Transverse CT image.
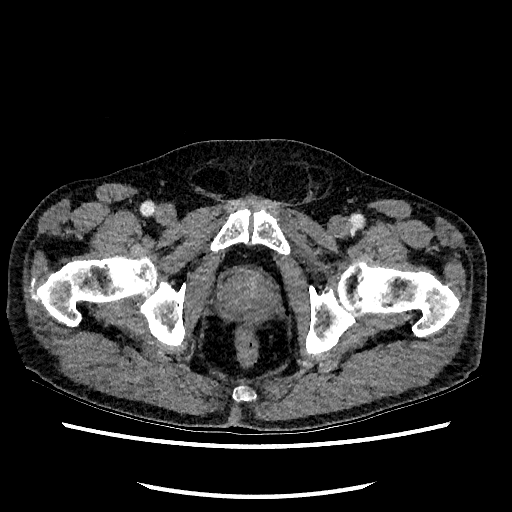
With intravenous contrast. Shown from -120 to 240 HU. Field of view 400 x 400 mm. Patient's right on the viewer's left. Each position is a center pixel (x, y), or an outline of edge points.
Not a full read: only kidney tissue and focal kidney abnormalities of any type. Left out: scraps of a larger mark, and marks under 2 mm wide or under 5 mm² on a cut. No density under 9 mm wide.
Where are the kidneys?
No kidney is on this slice, which lies about 20 cm below the level of the kidneys.
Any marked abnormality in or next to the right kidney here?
No.
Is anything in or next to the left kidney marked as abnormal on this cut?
No.